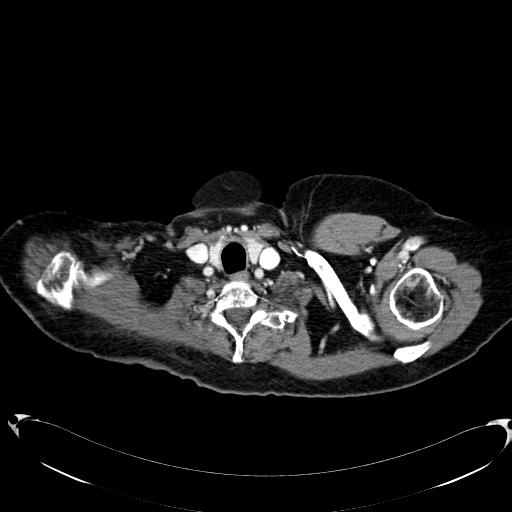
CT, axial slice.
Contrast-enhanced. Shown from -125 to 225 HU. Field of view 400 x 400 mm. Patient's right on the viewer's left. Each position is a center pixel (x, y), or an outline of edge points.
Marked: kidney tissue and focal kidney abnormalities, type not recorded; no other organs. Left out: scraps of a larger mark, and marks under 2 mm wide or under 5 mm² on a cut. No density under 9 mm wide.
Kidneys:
The slice lies above the level of the kidneys, by roughly 26 cm; no kidney tissue is cut.